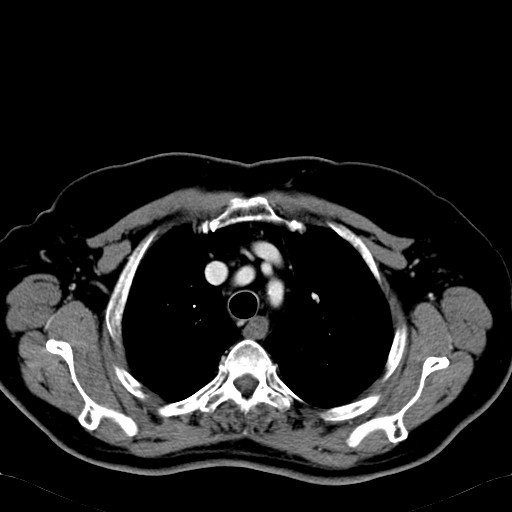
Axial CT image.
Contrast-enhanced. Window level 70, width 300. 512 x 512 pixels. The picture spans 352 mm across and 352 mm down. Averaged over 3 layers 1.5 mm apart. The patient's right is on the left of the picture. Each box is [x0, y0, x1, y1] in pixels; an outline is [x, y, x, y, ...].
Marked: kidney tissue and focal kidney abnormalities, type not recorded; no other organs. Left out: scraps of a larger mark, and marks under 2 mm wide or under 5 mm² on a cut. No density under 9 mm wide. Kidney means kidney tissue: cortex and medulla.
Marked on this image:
This slice is roughly 21 cm above the level of the kidney and shows no kidney.